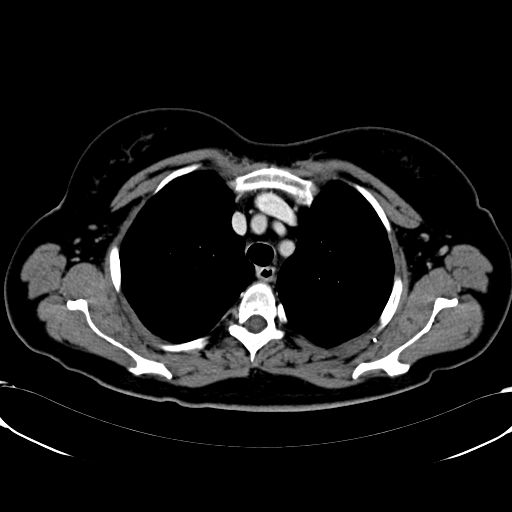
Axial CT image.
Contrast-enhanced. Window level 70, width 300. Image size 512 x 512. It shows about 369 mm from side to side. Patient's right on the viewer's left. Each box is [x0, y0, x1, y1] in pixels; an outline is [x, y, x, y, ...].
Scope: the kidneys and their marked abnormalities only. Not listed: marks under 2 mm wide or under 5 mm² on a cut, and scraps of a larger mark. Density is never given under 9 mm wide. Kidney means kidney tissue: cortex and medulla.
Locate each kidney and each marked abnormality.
This slice is roughly 20 cm above the level of the kidneys and shows no kidney.